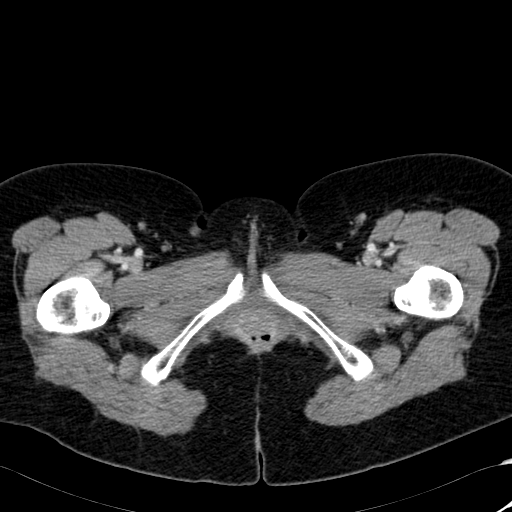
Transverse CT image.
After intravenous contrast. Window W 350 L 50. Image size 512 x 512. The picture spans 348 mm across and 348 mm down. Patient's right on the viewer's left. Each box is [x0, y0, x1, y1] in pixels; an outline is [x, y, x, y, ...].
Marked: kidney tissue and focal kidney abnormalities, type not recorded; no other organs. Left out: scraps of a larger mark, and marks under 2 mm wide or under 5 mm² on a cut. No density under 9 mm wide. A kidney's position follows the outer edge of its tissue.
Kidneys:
No kidney is on this slice, which lies about 19 cm below the level of the kidneys.